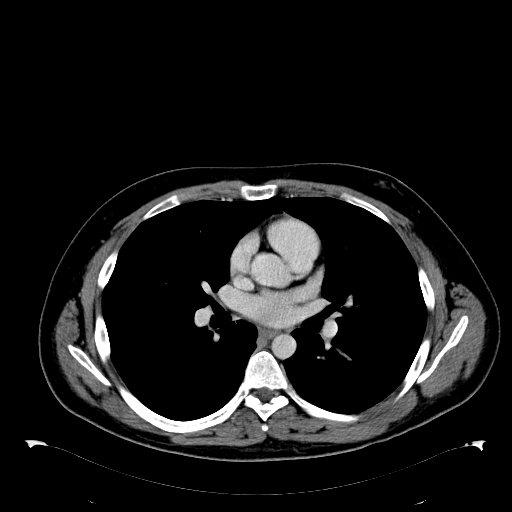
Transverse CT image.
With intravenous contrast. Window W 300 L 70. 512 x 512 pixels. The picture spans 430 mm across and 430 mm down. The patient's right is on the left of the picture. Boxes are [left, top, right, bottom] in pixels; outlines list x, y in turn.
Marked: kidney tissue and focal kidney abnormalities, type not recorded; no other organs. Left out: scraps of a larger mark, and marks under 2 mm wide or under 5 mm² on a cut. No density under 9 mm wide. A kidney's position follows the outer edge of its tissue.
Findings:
This slice is about 15 cm above the level of the kidneys and shows no kidney.